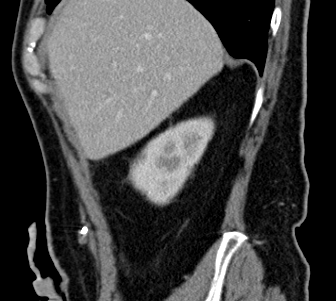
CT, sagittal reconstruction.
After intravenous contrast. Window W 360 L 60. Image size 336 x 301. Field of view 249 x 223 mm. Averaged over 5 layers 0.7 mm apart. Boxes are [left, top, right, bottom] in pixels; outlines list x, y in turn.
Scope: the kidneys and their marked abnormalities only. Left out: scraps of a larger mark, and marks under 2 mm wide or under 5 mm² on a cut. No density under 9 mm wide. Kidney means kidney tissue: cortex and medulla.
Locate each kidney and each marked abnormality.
Right kidney tissue: outline [198, 118, 208, 118, 213, 122, 213, 133, 200, 160, 193, 167, 182, 187, 173, 198, 165, 203, 153, 202, 147, 197, 145, 193, 136, 188, 132, 183, 132, 165, 138, 159, 147, 144, 159, 134, 179, 123].